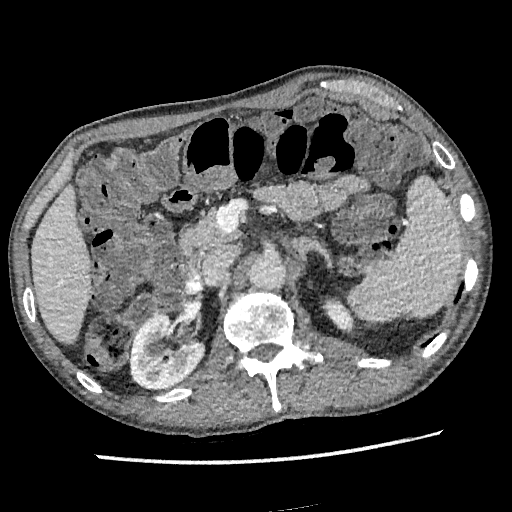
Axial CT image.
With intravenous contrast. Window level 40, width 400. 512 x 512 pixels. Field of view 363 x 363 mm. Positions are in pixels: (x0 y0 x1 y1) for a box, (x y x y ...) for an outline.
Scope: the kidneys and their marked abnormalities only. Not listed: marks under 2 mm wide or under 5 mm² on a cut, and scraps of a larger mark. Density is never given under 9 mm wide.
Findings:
Right kidney tissue: outline (155 315 166 315 169 317 169 326 171 327 171 334 161 336 161 334 158 331 154 334 152 336 153 338 150 339 151 342 145 346 145 353 148 356 152 358 162 356 162 361 160 362 166 363 173 355 180 351 183 346 189 346 195 341 205 344 205 355 203 356 202 360 197 363 196 367 193 369 193 371 190 373 188 377 182 379 181 381 164 390 153 390 145 388 144 386 138 384 132 377 130 368 130 357 133 349 133 342 141 327), cut through its mid portion. Left kidney (321 297 355 333); the slice crosses its upper pole.
[{"finding": "focal abnormality", "kidney": "right", "size": "23 by 22 mm", "density": "mean about 30 HU, hypodense to the adjacent parenchyma (155 HU)", "location": "outline (159 331 162 336 170 335 174 341 174 343 170 339 166 340 164 338 159 342 160 343 166 344 164 347 165 348 172 345 173 351 169 350 168 351 170 359 167 363 160 363 162 360 161 356 151 358 145 354 146 349 145 345 151 341 150 338 151 339 153 337 152 335)"}]
No focal abnormality is marked in the left kidney on this image.